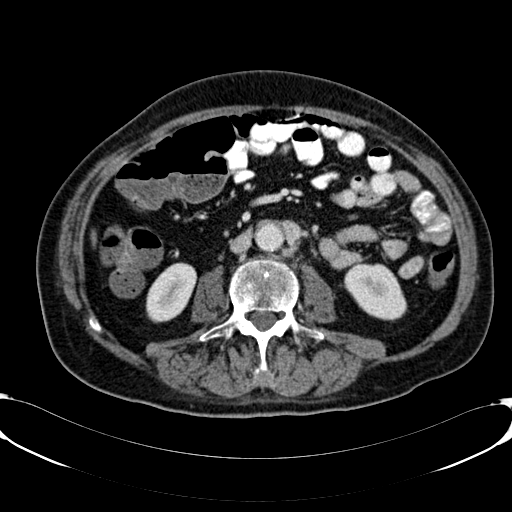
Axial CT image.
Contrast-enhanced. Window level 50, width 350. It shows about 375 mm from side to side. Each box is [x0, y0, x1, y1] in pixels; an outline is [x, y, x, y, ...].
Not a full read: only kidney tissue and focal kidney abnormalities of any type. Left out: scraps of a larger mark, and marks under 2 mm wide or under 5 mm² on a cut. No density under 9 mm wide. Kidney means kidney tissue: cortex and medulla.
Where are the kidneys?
Right kidney tissue: [144, 261, 198, 324], at the level of its lower third. Left kidney tissue: [343, 262, 409, 322]; the slice crosses its lower third.
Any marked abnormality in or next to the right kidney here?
No. The right kidney shows no marked abnormality here.
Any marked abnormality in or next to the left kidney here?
No. No focal abnormality is marked in the left kidney on this image.